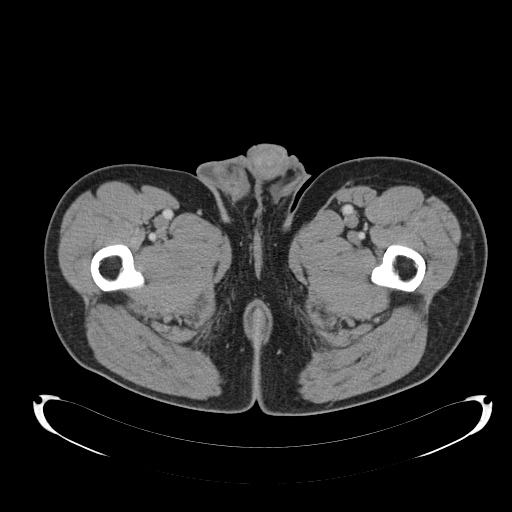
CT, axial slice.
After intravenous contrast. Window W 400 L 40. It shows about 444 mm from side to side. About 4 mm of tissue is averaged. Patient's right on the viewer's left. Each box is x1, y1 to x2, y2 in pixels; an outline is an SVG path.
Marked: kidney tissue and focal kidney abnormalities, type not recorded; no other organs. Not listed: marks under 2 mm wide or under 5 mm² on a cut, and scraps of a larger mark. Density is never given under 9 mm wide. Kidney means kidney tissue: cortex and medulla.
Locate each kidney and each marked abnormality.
The slice lies below the level of the kidneys, by roughly 25 cm; no kidney tissue is cut.